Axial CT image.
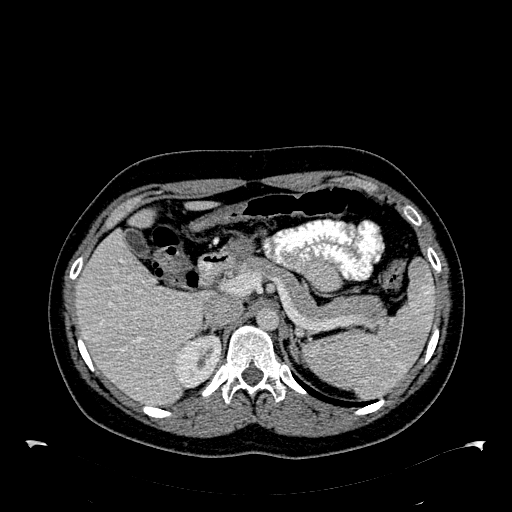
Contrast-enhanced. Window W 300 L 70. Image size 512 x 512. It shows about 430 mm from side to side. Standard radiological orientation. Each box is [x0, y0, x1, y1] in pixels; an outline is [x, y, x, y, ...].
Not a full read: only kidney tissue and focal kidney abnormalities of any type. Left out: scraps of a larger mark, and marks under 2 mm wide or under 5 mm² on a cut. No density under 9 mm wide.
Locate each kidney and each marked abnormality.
Right kidney tissue: outline [210, 337, 217, 338, 221, 344, 221, 352, 216, 365, 211, 374, 206, 379, 192, 385, 184, 385, 176, 372, 176, 361, 178, 357, 183, 350, 191, 344, 202, 338], at the level of its upper pole. The left kidney is not seen on this cut.
The right kidney shows no marked abnormality here.